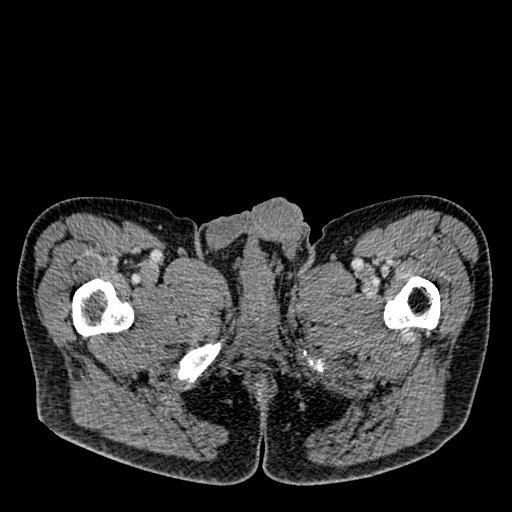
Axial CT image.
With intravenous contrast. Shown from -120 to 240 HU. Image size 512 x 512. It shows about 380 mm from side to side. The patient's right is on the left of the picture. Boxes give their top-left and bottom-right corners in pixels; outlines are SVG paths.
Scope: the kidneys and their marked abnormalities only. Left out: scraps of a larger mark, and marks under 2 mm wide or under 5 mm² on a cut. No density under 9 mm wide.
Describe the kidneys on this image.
The slice lies below the level of the kidney, by about 23 cm; no kidney tissue is cut.